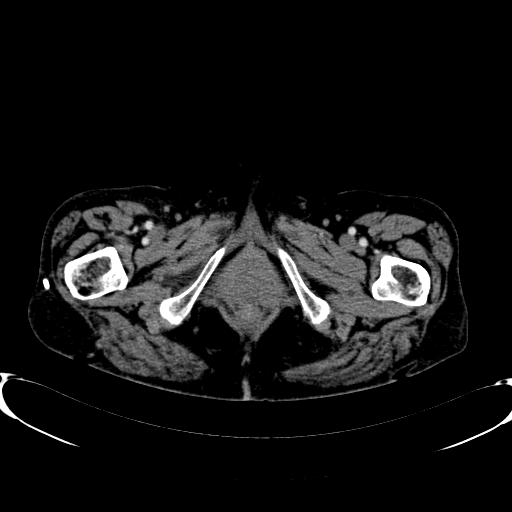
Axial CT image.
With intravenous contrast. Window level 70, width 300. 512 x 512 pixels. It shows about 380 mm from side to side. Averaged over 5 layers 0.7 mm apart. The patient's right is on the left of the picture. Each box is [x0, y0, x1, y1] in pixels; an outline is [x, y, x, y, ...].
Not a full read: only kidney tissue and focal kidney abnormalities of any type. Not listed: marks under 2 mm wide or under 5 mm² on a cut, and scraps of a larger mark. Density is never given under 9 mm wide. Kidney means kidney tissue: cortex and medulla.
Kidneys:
No kidney is on this slice, which lies roughly 18 cm below the level of the kidney.